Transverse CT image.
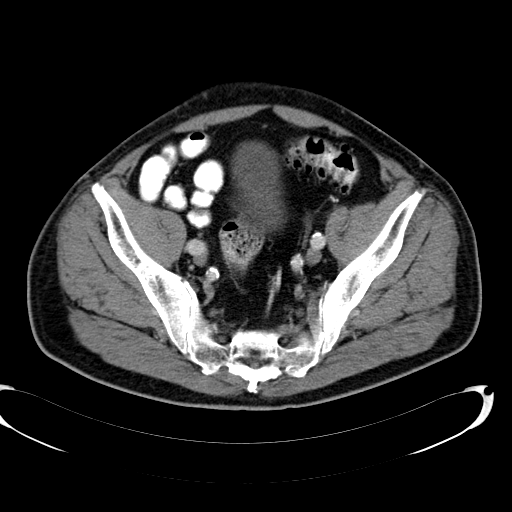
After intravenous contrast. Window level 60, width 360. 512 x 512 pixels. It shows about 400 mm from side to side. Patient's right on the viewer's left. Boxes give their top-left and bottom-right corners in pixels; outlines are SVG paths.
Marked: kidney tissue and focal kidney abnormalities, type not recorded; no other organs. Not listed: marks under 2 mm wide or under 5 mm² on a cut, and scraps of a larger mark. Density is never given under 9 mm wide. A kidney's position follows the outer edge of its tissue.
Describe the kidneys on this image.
No kidney is on this slice, which lies roughly 10 cm below the level of the kidney.